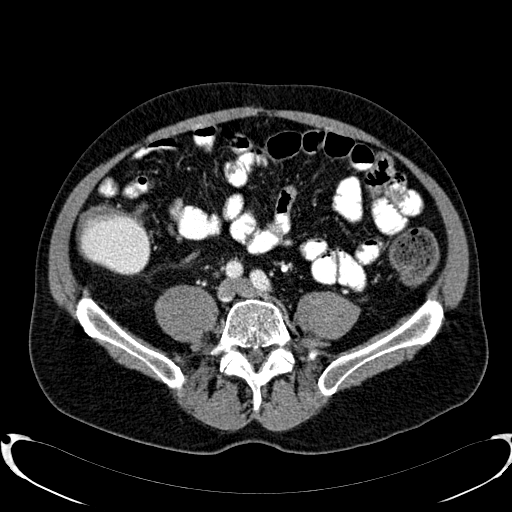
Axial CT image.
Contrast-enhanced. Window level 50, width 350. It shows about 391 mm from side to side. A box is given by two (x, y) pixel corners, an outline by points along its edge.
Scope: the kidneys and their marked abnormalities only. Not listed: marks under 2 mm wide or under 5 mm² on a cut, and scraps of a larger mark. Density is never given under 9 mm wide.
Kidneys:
The slice lies below the level of the kidney, by roughly 3 cm; no kidney tissue is cut.